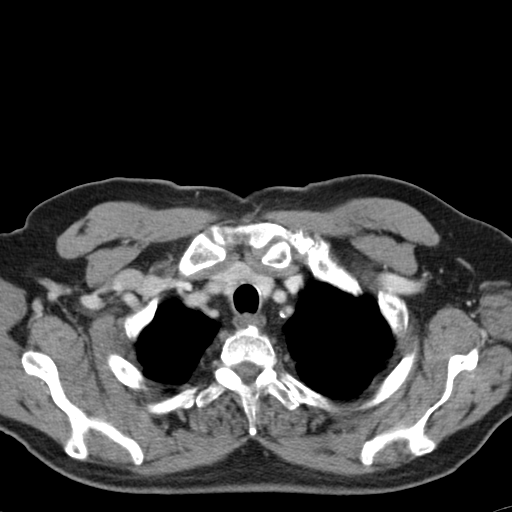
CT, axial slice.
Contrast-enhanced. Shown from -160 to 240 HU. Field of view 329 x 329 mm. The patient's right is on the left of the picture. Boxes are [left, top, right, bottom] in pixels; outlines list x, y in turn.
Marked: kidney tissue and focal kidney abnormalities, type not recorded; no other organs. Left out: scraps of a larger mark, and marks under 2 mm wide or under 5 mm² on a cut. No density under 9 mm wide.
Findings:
The slice lies above the level of the kidneys, by roughly 21 cm; no kidney tissue is cut.